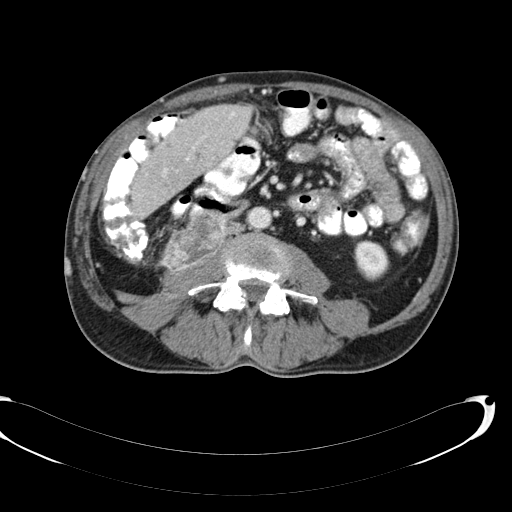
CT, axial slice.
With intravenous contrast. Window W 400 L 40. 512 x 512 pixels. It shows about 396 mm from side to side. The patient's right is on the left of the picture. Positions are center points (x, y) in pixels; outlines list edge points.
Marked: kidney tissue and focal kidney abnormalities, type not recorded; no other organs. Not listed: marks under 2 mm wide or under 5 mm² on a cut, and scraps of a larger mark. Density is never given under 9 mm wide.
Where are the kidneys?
No right kidney on this image. Left kidney tissue: outline (365, 240) (368, 240) (369, 242) (379, 244) (383, 248) (385, 254) (388, 257) (387, 269) (379, 277) (376, 278) (367, 278) (359, 270) (357, 265) (356, 259) (357, 246) (358, 243) (364, 242), at the level of its lower pole.
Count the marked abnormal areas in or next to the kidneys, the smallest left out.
None.
The left kidney shows no marked focal lesion here.